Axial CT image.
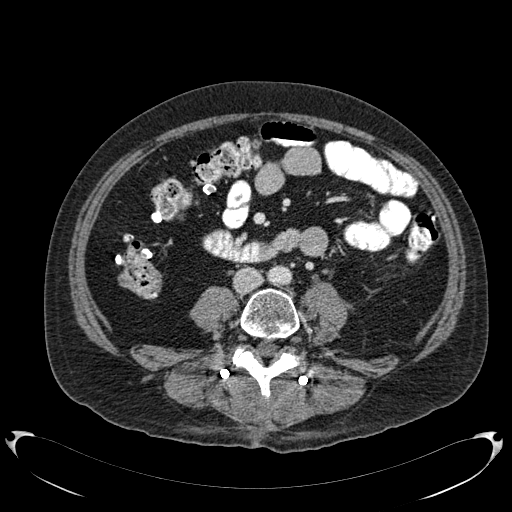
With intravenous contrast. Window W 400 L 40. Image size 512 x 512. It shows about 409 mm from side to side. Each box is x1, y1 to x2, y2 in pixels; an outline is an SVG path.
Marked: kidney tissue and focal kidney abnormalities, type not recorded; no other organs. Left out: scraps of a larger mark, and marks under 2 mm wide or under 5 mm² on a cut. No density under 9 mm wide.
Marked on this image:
This slice is less than 3 cm below the level of the kidneys and shows no kidney.